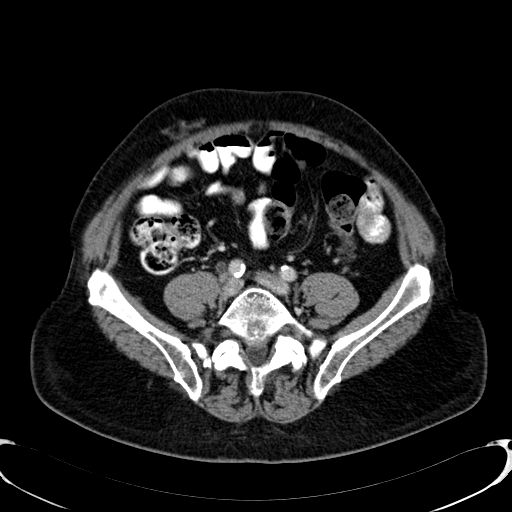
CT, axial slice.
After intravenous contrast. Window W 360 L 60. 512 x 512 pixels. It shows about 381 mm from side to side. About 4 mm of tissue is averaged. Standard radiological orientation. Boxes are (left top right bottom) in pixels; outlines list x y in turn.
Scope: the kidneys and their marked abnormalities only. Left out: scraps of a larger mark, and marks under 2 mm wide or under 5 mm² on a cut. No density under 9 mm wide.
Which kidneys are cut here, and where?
No kidney is on this slice, which lies roughly 6 cm below the level of the kidneys.
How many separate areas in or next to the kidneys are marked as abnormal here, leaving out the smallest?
None.